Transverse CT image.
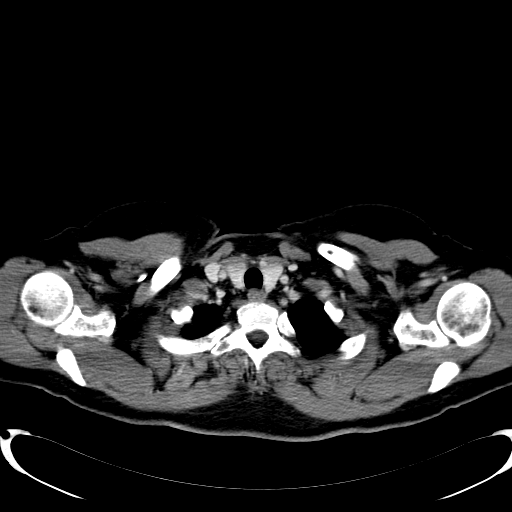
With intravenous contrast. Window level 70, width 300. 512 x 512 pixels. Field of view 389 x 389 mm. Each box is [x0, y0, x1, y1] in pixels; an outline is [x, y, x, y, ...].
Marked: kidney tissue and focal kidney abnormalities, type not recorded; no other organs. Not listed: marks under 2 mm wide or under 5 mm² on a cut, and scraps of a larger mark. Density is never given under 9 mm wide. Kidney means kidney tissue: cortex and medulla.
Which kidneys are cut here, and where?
This slice is roughly 24 cm above the level of the kidneys and shows no kidney.
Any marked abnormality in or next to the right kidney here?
No.
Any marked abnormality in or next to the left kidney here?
No.